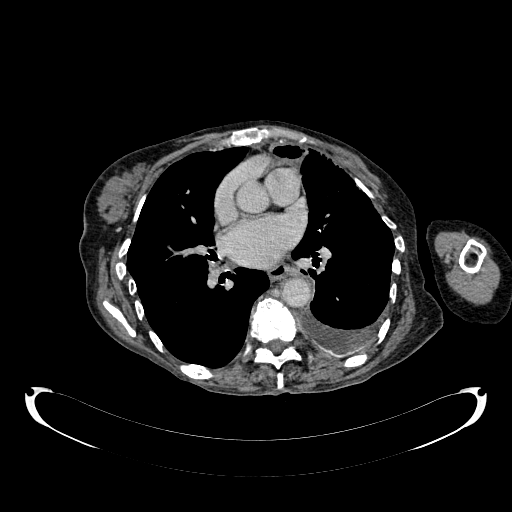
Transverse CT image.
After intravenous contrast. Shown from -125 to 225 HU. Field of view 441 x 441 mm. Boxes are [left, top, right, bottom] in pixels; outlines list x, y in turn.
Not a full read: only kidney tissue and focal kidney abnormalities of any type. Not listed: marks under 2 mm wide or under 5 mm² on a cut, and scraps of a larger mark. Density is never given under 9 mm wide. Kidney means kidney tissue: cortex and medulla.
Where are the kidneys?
No kidney is on this slice, which lies roughly 9 cm above the level of the kidneys.
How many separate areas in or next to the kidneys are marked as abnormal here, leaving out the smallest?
None.